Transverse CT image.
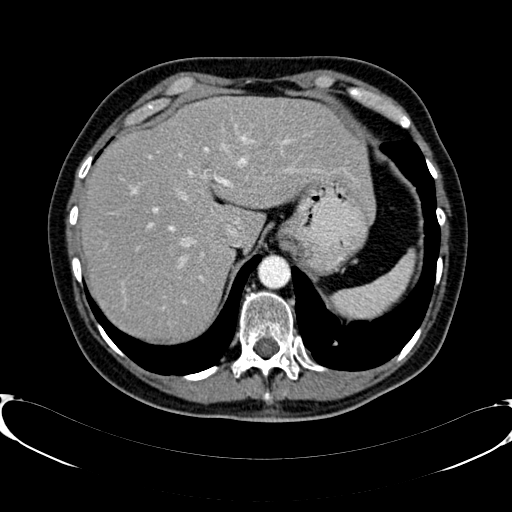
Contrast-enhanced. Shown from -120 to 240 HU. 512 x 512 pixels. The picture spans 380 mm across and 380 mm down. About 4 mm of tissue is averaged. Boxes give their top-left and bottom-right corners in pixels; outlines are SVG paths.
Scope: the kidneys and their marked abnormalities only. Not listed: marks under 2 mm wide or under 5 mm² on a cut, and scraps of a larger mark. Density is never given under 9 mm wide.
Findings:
The slice lies above the level of the kidneys, by roughly 4 cm; no kidney tissue is cut.